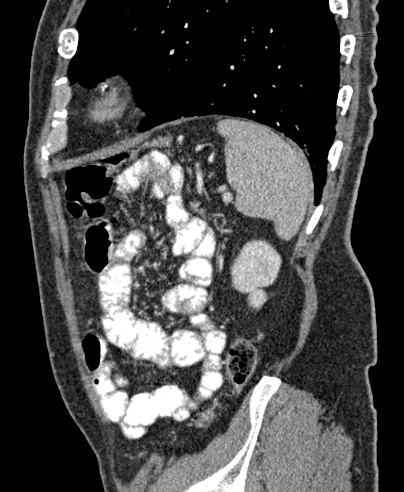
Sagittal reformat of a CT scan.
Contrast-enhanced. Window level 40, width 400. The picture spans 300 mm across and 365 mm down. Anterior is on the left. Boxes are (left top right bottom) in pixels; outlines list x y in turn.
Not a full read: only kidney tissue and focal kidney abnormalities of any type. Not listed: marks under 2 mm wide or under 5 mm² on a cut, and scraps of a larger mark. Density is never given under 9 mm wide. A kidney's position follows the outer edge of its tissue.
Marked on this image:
Left kidney tissue: outline (257 240 268 243 281 258 281 270 276 280 271 285 258 289 266 293 265 302 261 306 252 306 249 303 249 296 245 293 239 292 232 285 233 278 231 271 236 257 242 251 246 243 254 242).
The left kidney shows no marked focal lesion here.